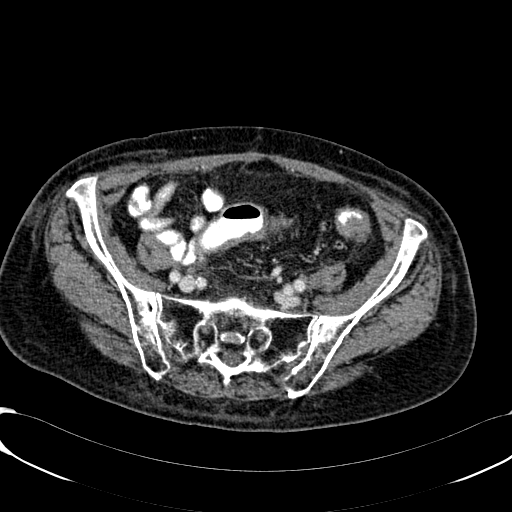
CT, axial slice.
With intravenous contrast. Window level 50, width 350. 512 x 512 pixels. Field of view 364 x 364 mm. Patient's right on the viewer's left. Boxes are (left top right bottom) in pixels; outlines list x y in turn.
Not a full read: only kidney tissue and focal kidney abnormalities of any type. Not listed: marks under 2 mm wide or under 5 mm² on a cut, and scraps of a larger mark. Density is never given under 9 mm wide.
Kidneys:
No kidney is on this slice, which lies roughly 6 cm below the level of the kidneys.